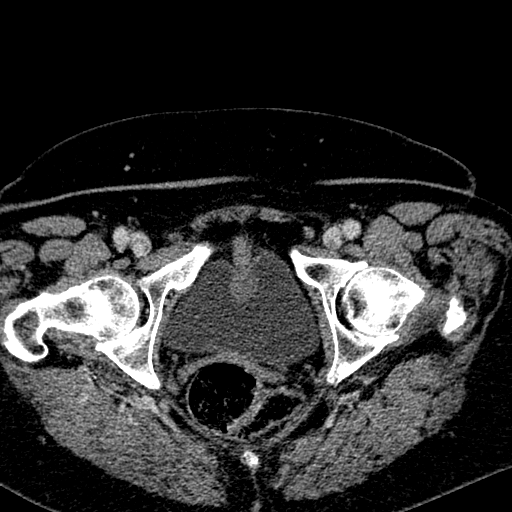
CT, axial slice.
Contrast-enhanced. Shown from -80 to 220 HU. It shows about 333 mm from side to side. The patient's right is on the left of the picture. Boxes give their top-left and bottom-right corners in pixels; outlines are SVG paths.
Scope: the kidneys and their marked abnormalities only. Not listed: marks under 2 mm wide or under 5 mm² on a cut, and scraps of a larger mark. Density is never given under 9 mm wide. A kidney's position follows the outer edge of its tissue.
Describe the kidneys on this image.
This slice is about 16 cm below the level of the kidneys and shows no kidney.